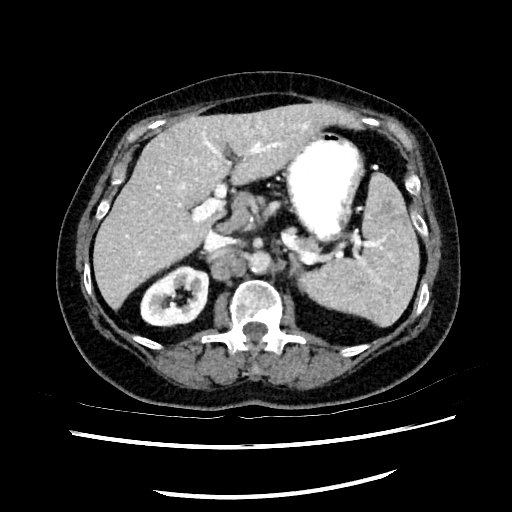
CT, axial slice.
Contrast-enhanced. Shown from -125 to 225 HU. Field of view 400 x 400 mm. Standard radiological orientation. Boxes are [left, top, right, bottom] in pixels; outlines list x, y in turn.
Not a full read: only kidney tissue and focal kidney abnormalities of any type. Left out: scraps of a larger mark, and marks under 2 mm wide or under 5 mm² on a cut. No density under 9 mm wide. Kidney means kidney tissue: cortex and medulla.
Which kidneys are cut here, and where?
Right kidney tissue: [139, 265, 210, 328]. No left kidney on this image.
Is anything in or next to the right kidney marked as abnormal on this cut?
None to list on this cut.
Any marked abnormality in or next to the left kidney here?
No.